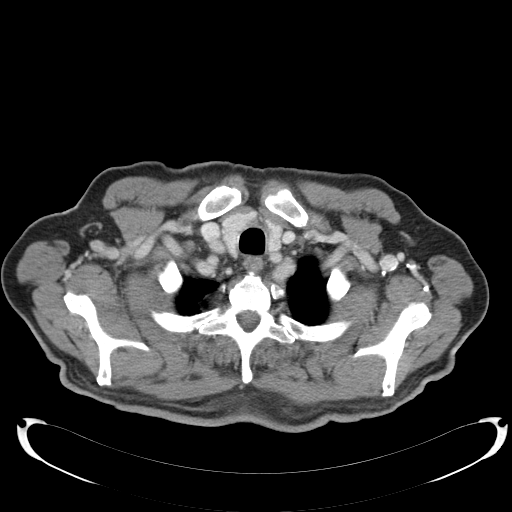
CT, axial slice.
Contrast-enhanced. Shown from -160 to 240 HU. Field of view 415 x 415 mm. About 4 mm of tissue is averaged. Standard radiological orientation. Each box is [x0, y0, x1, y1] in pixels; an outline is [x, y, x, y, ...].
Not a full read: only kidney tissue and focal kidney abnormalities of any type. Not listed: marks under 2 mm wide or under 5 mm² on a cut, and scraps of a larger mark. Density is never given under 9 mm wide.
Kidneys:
No kidney is on this slice, which lies about 29 cm above the level of the kidneys.